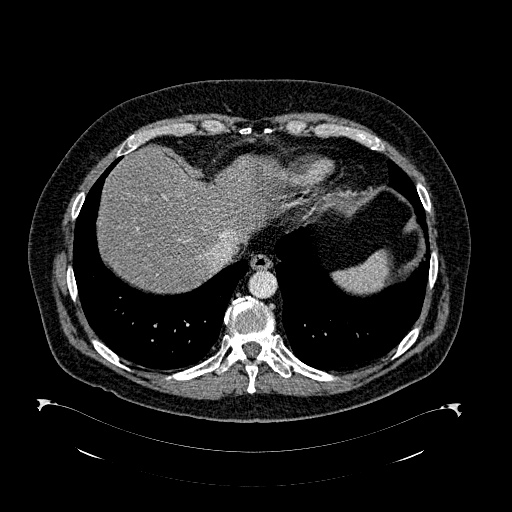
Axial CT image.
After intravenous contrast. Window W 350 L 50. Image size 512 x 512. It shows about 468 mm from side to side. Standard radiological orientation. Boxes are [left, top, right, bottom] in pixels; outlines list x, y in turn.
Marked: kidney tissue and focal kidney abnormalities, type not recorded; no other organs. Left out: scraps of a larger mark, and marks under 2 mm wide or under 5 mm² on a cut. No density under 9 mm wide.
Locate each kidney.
No kidney is on this slice, which lies about 6 cm above the level of the kidneys.
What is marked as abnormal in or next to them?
None.